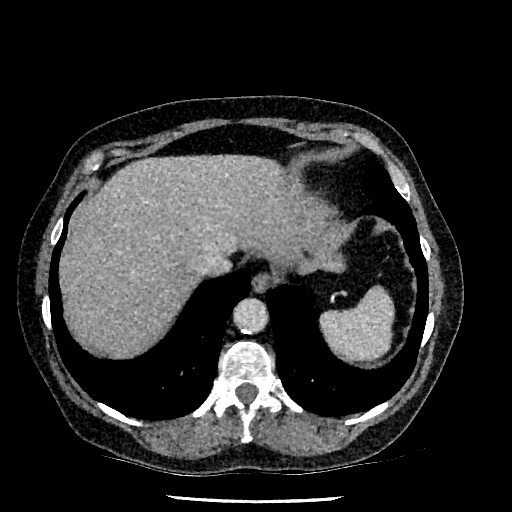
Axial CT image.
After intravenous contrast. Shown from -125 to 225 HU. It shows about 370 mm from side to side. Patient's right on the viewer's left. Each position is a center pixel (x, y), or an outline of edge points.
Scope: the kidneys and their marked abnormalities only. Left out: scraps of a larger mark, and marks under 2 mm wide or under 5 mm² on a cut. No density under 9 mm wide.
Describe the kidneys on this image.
This slice is about 4 cm above the level of the kidneys and shows no kidney.